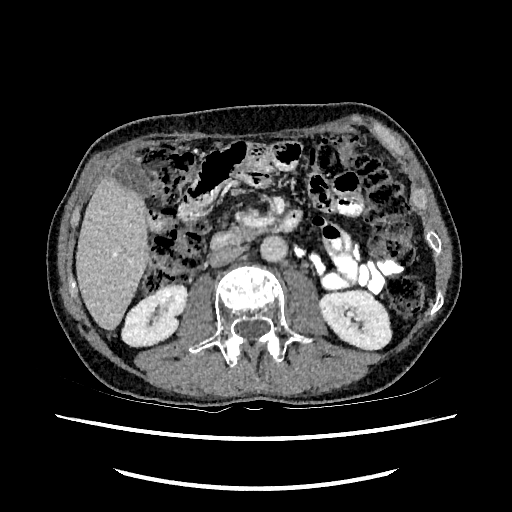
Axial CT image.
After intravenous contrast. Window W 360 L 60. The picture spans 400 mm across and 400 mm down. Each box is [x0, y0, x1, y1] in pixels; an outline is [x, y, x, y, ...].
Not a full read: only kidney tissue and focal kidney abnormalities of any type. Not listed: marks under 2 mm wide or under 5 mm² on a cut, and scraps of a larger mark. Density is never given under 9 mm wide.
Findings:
The right renal parenchyma is at [120, 284, 188, 348]; the slice crosses its lower pole. Left kidney tissue: [317, 289, 393, 353]; the slice crosses its lower pole.
No abnormality is recorded in either kidney on this cut.